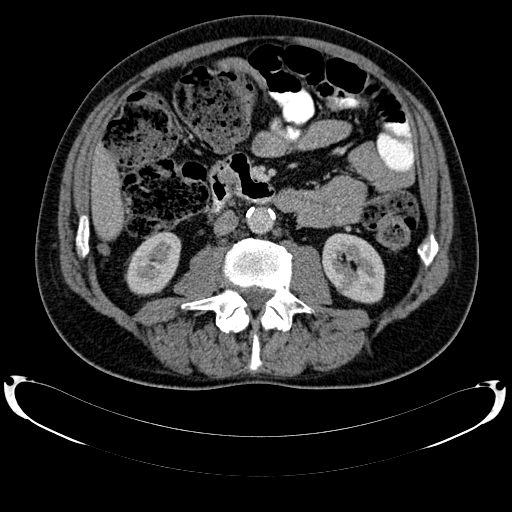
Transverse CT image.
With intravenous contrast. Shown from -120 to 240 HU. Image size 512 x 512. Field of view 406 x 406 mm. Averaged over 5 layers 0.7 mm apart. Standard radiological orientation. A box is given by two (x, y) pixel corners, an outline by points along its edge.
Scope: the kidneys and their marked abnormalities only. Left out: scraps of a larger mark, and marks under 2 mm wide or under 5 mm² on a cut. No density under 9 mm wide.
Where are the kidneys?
Right kidney tissue: outline (161, 232) (173, 233) (172, 234) (176, 236) (181, 242) (181, 256) (178, 268) (167, 285) (162, 290) (151, 295) (136, 294) (131, 290) (128, 285) (126, 279) (127, 267) (133, 254) (142, 243) (146, 239), at the level of its lower pole. Left kidney tissue: outline (336, 234) (347, 234) (356, 236) (367, 242) (378, 253) (385, 268) (384, 294) (382, 299) (378, 303) (356, 302) (341, 294) (341, 291) (349, 286) (348, 283) (343, 282) (337, 289) (328, 280) (322, 264) (322, 252) (327, 239) (330, 236); the slice crosses its lower pole.
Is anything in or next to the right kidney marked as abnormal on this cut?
None to list on this cut.
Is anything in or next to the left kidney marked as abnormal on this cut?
Yes. The left kidney has an abnormality of 1.0 x 0.6 cm, posteromedial part, at (336, 281)-(350, 292).